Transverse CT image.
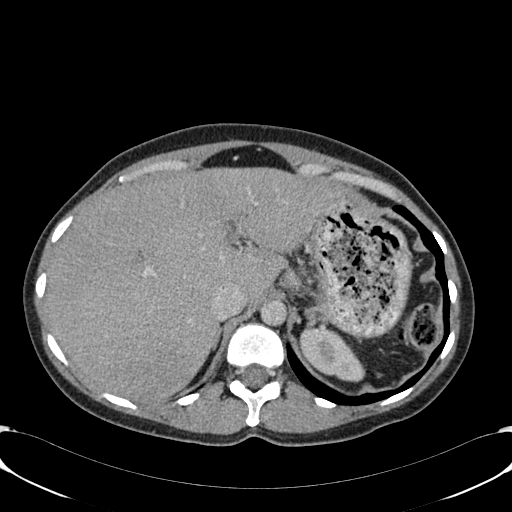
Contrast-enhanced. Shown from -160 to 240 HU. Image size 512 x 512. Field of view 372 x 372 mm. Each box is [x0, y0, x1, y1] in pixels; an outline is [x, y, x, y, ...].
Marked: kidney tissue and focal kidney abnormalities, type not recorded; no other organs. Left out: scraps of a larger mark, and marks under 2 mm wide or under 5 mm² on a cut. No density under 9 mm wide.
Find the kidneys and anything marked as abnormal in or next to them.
No right kidney on this image. Left kidney [298, 326, 367, 384], at the level of its upper pole.
The left kidney shows no marked lesion here.